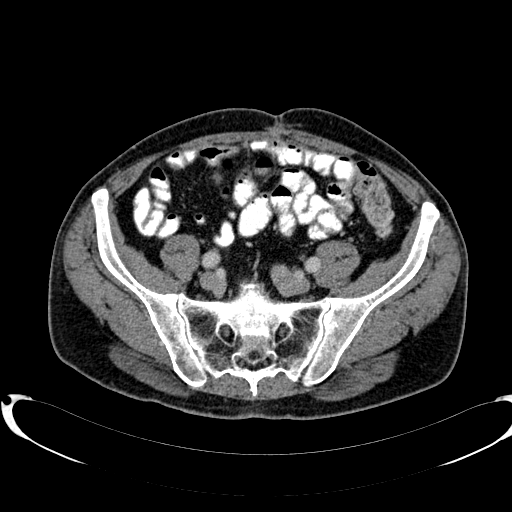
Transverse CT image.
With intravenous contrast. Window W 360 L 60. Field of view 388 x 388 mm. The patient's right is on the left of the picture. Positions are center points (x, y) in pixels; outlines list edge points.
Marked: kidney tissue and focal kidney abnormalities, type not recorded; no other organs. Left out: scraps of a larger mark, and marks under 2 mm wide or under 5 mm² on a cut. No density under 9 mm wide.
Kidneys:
This slice is roughly 7 cm below the level of the kidneys and shows no kidney.